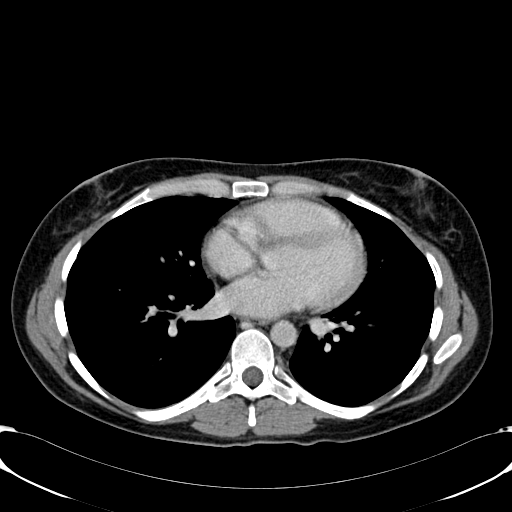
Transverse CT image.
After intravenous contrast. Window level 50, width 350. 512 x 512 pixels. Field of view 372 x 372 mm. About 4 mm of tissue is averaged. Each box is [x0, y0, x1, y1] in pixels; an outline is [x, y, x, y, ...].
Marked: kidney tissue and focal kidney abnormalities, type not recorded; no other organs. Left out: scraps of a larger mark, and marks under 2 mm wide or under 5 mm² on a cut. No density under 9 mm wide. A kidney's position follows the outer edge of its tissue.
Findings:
This slice is about 8 cm above the level of the kidneys and shows no kidney.